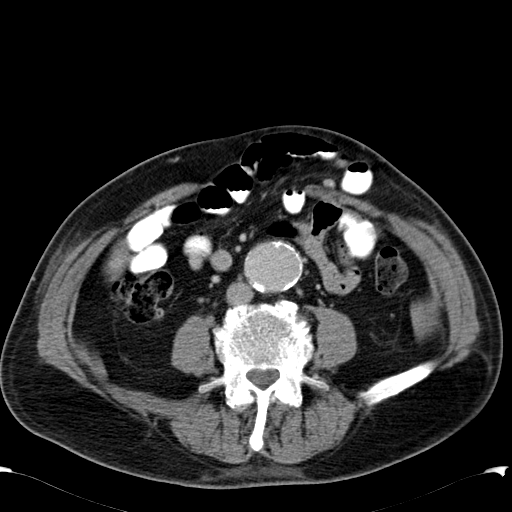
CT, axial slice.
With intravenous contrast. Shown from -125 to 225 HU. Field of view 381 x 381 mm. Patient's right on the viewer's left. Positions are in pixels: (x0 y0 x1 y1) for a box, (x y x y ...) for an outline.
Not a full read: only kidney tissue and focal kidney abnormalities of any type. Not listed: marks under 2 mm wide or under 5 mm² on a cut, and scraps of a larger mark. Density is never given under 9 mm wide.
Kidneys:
This slice is less than 3 cm below the level of the kidneys and shows no kidney.